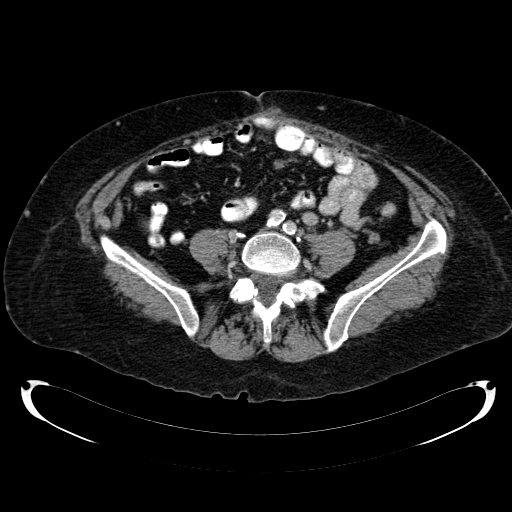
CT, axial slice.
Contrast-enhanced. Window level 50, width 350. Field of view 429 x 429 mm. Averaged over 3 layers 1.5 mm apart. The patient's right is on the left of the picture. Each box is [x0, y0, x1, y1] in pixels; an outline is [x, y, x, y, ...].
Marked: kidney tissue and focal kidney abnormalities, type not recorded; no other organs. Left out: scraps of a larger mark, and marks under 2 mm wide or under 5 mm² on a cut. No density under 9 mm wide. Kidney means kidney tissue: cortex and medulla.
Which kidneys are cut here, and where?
This slice is roughly 5 cm below the level of the kidney and shows no kidney.
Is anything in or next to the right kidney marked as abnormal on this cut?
No.
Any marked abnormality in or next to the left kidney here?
No.